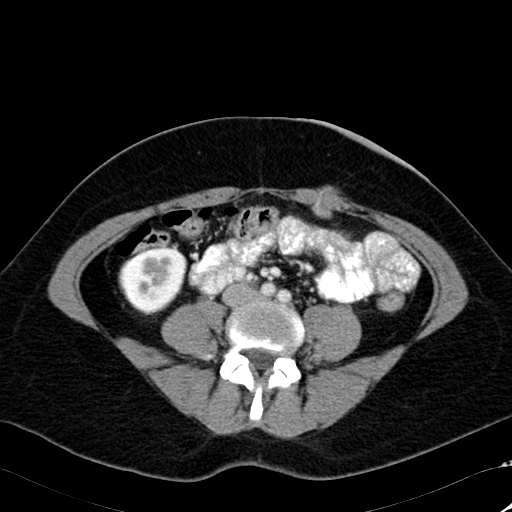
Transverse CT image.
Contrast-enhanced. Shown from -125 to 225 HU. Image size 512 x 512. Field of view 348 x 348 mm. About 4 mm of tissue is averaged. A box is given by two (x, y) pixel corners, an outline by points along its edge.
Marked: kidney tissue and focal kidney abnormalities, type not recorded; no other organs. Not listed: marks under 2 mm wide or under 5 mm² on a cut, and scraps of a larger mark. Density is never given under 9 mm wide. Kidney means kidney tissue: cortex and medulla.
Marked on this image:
Right kidney tissue: (119, 246)-(187, 314); the slice crosses its lower pole. No left kidney on this image.
No focal lesion is recorded in the right kidney on this cut.